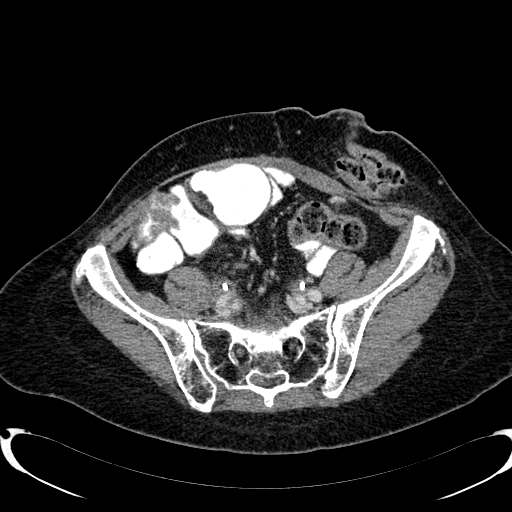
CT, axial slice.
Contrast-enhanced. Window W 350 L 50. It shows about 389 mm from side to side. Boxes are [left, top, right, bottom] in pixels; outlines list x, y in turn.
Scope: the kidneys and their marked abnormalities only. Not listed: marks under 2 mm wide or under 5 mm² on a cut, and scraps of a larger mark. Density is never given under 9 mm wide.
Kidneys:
This slice is roughly 9 cm below the level of the kidneys and shows no kidney.